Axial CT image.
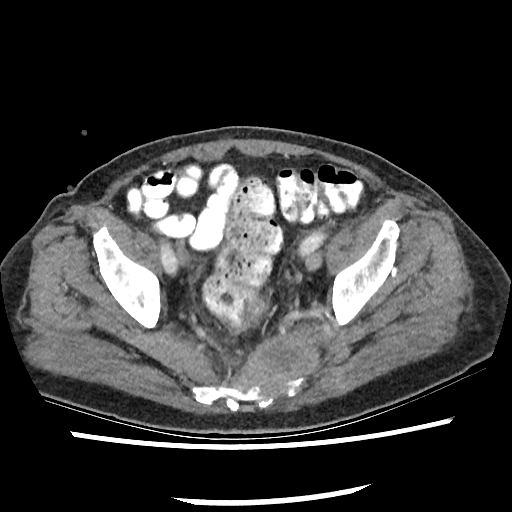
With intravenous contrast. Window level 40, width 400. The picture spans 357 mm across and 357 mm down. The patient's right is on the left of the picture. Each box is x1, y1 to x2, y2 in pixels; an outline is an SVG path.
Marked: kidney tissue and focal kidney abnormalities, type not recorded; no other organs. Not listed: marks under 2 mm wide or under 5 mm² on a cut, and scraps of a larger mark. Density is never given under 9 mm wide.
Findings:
This slice is roughly 7 cm below the level of the kidneys and shows no kidney.